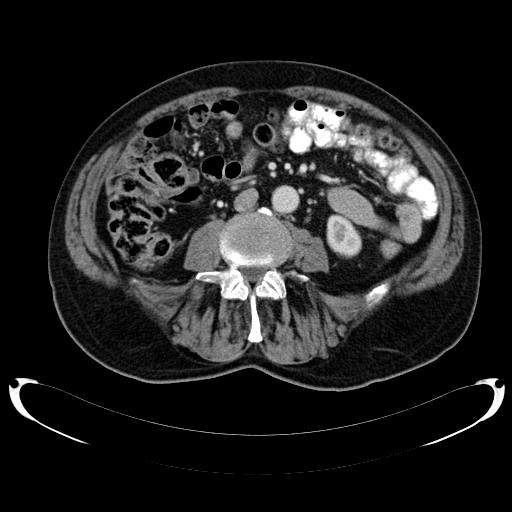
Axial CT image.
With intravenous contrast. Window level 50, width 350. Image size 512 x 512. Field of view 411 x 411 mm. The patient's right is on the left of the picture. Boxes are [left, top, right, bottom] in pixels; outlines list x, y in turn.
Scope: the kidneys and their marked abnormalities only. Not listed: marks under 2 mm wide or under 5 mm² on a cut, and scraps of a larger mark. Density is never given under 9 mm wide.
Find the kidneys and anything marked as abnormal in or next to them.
No right kidney on this image. Left kidney tissue: outline [333, 215, 347, 219, 359, 234, 361, 239, 361, 248, 356, 255, 350, 257, 343, 257, 335, 252, 328, 244, 327, 223, 329, 218]; the slice crosses its lower third.
No focal abnormality is marked in the left kidney on this image.